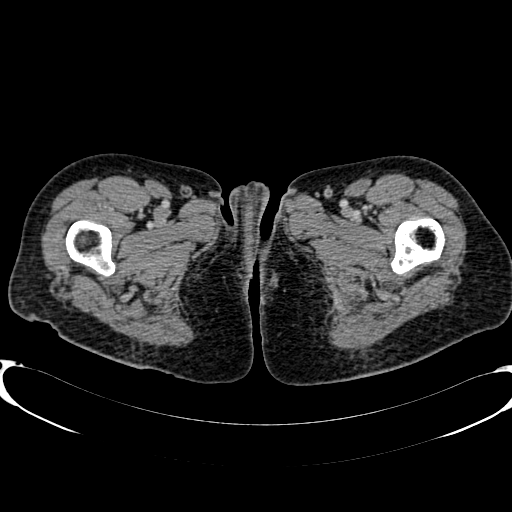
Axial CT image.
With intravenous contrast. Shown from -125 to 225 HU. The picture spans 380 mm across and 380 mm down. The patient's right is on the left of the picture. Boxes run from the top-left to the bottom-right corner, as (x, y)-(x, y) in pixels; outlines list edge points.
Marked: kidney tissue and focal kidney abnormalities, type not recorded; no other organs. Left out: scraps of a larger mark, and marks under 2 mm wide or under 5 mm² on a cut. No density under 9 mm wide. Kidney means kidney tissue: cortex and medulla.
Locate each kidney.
This slice is about 22 cm below the level of the kidneys and shows no kidney.
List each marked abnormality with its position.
None.